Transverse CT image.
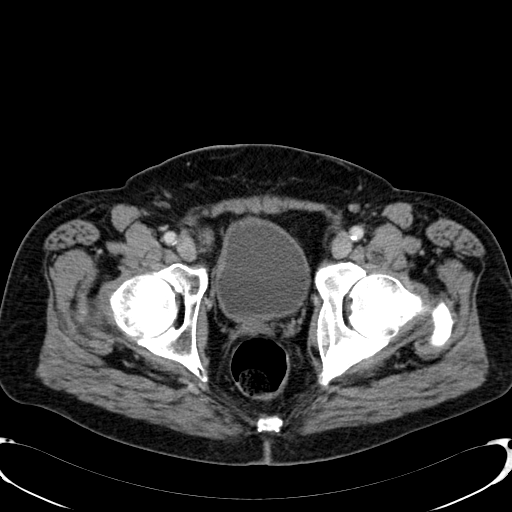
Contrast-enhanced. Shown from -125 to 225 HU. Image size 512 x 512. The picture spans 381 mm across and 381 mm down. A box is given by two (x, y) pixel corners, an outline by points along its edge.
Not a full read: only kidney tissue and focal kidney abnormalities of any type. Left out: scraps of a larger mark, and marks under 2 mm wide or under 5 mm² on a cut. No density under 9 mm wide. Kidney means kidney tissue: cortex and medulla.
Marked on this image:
No kidney is on this slice, which lies about 17 cm below the level of the kidneys.